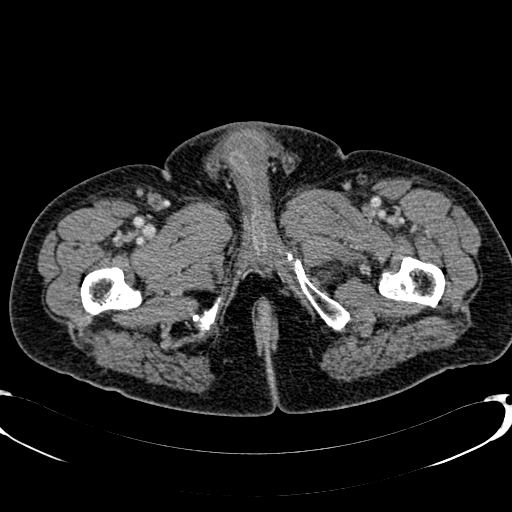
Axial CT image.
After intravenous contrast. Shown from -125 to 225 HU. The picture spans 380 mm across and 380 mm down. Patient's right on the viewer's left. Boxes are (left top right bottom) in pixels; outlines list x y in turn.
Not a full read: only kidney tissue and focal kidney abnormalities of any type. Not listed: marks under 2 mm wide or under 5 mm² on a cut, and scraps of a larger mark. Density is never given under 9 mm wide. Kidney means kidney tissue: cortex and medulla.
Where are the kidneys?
This slice is about 24 cm below the level of the kidneys and shows no kidney.
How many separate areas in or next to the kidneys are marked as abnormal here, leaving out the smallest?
None.